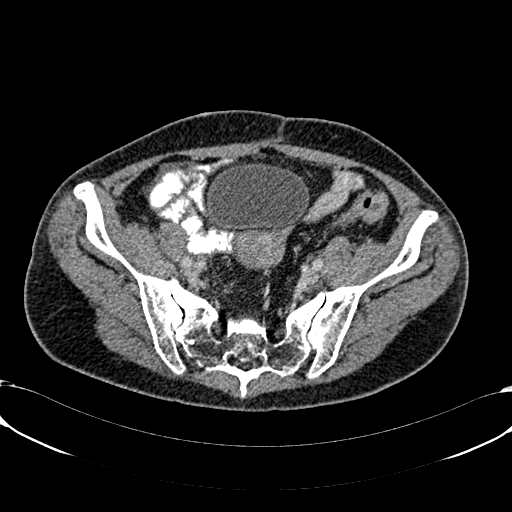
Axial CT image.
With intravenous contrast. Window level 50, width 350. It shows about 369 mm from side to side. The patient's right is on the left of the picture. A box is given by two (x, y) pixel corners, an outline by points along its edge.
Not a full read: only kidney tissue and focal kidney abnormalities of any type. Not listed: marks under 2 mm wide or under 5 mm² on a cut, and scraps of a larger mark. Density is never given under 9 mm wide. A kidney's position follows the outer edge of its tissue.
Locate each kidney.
No kidney is on this slice, which lies roughly 9 cm below the level of the kidneys.
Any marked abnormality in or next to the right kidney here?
No.
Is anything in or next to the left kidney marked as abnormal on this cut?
No.